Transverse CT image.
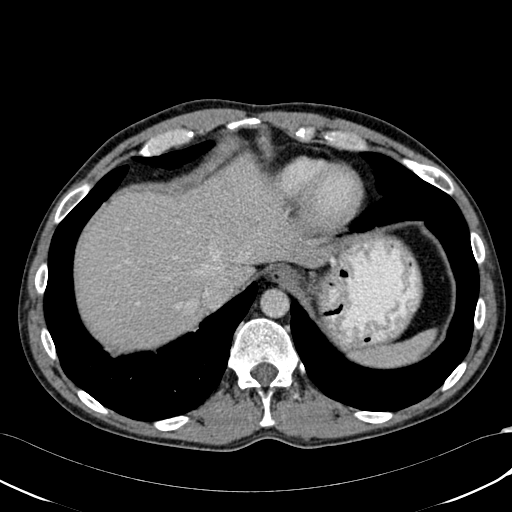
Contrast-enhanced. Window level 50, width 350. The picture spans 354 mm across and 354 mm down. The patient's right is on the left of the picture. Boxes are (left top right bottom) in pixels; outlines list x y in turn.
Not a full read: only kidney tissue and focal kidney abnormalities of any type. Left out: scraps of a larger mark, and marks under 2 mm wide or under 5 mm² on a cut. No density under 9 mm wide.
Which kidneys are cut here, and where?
No kidney is on this slice, which lies roughly 5 cm above the level of the kidneys.
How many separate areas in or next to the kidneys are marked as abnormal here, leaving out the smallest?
None.